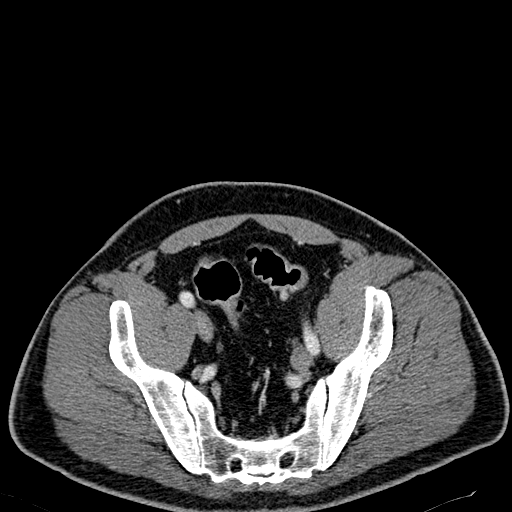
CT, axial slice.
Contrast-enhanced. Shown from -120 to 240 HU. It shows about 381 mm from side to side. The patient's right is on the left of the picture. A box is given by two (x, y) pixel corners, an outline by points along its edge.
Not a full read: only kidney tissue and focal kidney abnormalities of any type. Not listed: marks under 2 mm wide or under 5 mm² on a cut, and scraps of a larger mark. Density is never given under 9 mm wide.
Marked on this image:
This slice is about 13 cm below the level of the kidneys and shows no kidney.